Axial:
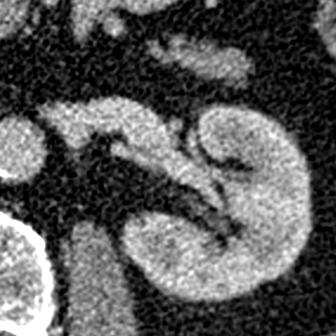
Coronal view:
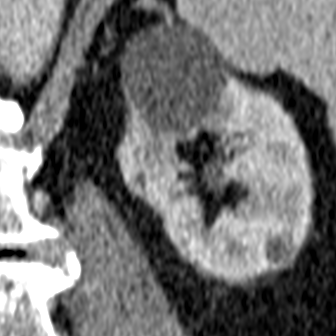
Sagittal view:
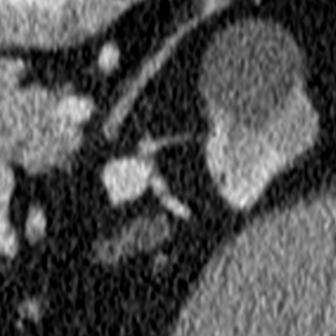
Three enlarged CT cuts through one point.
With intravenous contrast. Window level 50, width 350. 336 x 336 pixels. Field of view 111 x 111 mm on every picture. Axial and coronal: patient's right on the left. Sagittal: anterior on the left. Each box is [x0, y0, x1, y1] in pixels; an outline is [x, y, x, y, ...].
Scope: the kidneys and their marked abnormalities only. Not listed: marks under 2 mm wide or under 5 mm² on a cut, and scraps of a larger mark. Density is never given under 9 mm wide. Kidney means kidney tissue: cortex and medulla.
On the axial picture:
Left kidney tissue: [119, 102, 316, 304], cut through its interpolar region.
- 5 x 4 mm lesion of the left kidney, medial part, at [130, 213, 148, 229].
- Left renal lesion, at [213, 279, 231, 293]; under 5 mm on this cut.
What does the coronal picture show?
Left kidney tissue: outline [225, 66, 283, 107, 300, 134, 307, 157, 307, 166, 312, 173, 312, 185, 314, 188, 314, 206, 311, 226, 302, 243, 298, 245, 287, 232, 271, 233, 264, 246, 265, 259, 271, 268, 268, 272, 238, 285, 232, 285, 211, 277, 184, 259, 182, 252, 175, 245, 167, 221, 163, 215, 135, 192, 136, 187, 142, 187, 146, 184, 145, 180, 139, 178, 133, 184, 134, 186, 130, 186, 122, 176, 119, 161, 129, 106, 134, 106, 139, 120, 156, 132, 165, 136, 186, 134, 186, 139, 176, 148, 177, 179, 180, 183, 184, 183, 186, 188, 196, 198, 206, 218, 218, 218, 225, 209, 240, 197, 241, 189, 237, 182, 230, 176, 229, 164, 230, 161, 236, 157, 237, 152, 243, 150, 245, 147, 242, 142, 234, 138, 216, 137, 209, 133, 197, 132, 196, 128, 217, 109, 225, 99, 228, 78, 223, 69].
- The left kidney has a lesion of 38 x 33 mm, medial upper pole, outline [167, 22, 188, 24, 200, 33, 212, 46, 216, 58, 228, 75, 224, 103, 193, 131, 179, 136, 161, 135, 141, 123, 131, 101, 122, 90, 121, 83, 121, 56, 127, 49, 136, 30].
- Left renal lesion, at [131, 175, 148, 189]; under 5 mm on this cut.
- Lesion of the left kidney, lateral part, 12 x 12 mm, at [261, 230, 301, 270].
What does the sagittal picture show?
Left kidney tissue: outline [213, 111, 224, 122, 234, 128, 254, 129, 265, 133, 266, 139, 275, 148, 273, 152, 287, 161, 286, 166, 268, 183, 263, 193, 248, 206, 243, 208, 233, 206, 222, 196, 220, 188, 226, 184, 226, 180, 224, 178, 219, 182, 214, 182, 210, 174, 208, 165, 208, 144, 210, 137, 209, 116].
- The left kidney has a lesion of 50 x 36 mm, outline [249, 18, 265, 18, 283, 28, 290, 29, 303, 56, 302, 76, 295, 93, 306, 97, 314, 105, 318, 112, 319, 130, 311, 149, 294, 160, 281, 159, 273, 154, 274, 148, 265, 140, 265, 134, 251, 129, 235, 129, 224, 123, 210, 108, 200, 90, 200, 76, 203, 61, 206, 52, 219, 30, 221, 28, 227, 28, 241, 19].
- Lesion of the left kidney, at [214, 176, 229, 189]; under 5 mm on this cut.
The lesion at [130, 213, 148, 229] (axial), [131, 175, 148, 189] (coronal) and [214, 176, 229, 189] (sagittal) is one and the same: left kidney, medial part, at the junction of the interpolar region and upper pole, under 5 mm on the axial cut.